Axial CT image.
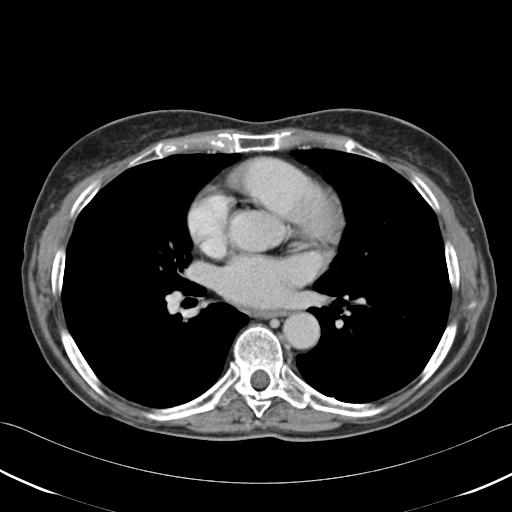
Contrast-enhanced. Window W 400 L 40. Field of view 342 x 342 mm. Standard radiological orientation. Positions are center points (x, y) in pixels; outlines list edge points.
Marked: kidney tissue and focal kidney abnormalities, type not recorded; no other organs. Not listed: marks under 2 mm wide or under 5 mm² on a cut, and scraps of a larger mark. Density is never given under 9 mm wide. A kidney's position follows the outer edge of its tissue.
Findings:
No kidney is on this slice, which lies about 12 cm above the level of the kidneys.